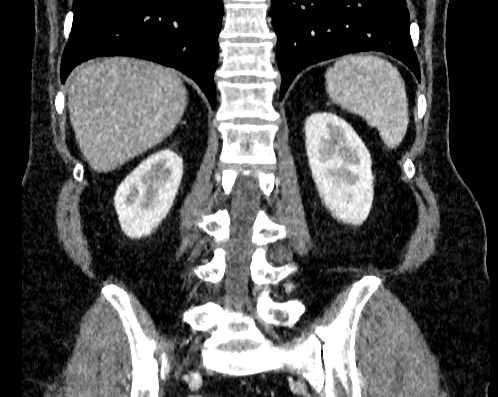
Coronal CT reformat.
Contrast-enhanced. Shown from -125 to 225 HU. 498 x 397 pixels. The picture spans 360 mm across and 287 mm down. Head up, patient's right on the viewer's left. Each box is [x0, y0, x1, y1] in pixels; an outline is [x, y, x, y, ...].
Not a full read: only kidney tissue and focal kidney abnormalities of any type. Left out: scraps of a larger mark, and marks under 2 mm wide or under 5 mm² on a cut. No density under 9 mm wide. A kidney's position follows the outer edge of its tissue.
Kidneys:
Right kidney [113, 147, 184, 240]. Left kidney tissue: [304, 110, 375, 224].
No focal abnormality is marked in either kidney on this image.